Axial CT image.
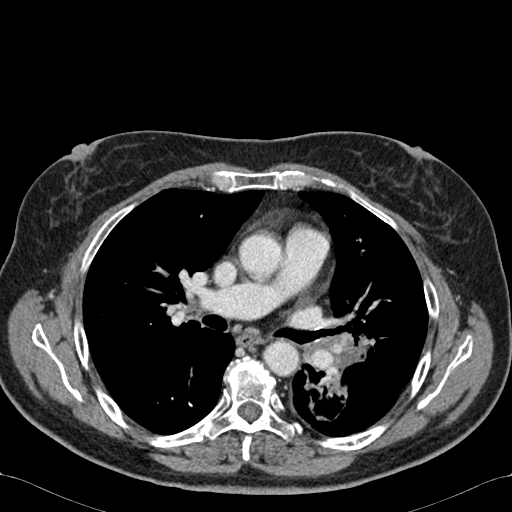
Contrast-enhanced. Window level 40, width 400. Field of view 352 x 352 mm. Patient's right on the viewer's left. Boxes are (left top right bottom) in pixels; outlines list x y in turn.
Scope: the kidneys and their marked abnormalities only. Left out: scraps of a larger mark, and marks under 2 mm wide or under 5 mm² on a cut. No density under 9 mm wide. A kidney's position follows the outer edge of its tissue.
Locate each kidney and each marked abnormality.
This slice is roughly 15 cm above the level of the kidney and shows no kidney.